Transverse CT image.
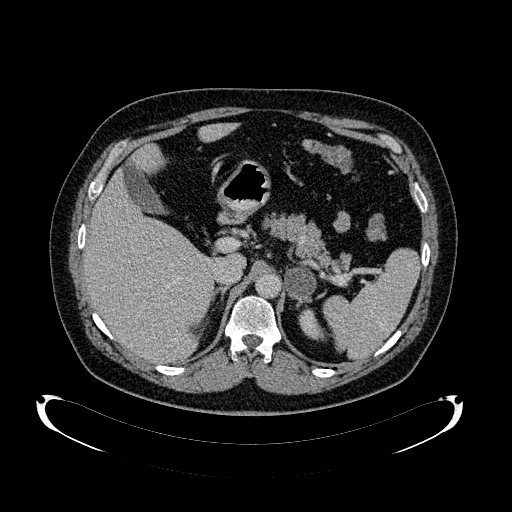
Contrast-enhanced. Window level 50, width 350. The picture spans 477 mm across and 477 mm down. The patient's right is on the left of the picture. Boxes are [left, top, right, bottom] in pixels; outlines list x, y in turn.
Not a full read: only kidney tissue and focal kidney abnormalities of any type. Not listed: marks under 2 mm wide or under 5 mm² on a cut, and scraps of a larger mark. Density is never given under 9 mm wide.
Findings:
This cut lies at the very end of the right kidney. Left kidney [296, 307, 327, 342], at the level of its upper pole.
The left kidney shows no marked abnormality here.